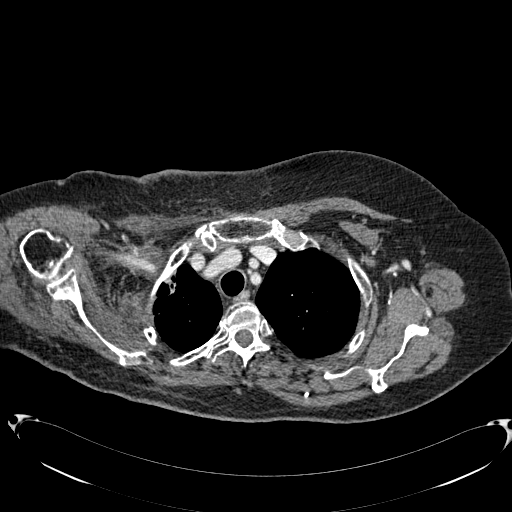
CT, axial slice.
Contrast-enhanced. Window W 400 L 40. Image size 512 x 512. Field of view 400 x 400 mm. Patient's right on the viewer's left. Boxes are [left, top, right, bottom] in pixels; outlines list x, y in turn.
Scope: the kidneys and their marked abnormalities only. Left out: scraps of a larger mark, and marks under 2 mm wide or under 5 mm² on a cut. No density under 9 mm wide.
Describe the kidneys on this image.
The slice lies above the level of the kidneys, by roughly 22 cm; no kidney tissue is cut.